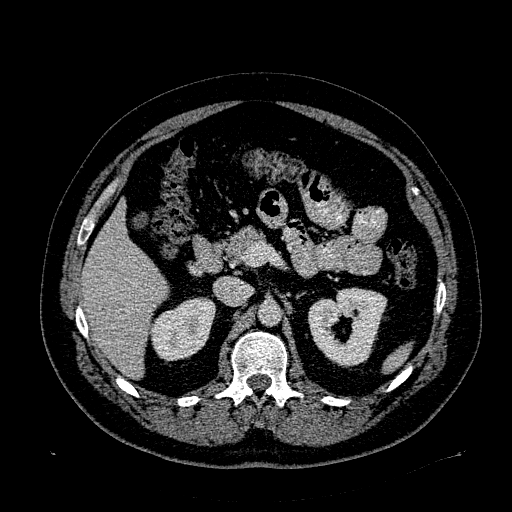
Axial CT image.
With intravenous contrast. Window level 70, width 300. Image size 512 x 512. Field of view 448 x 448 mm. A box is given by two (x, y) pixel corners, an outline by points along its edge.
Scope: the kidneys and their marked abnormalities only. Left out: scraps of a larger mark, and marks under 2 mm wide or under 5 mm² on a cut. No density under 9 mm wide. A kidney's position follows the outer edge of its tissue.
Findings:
Right kidney tissue: (150, 297)-(217, 362), cut through its upper pole. Left kidney (306, 287)-(388, 368).
No focal abnormality is marked in either kidney on this image.